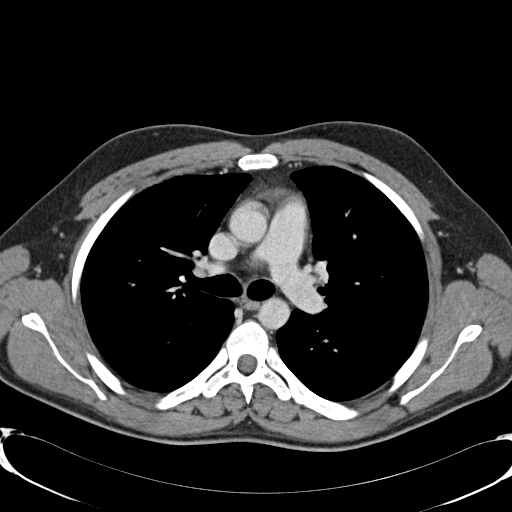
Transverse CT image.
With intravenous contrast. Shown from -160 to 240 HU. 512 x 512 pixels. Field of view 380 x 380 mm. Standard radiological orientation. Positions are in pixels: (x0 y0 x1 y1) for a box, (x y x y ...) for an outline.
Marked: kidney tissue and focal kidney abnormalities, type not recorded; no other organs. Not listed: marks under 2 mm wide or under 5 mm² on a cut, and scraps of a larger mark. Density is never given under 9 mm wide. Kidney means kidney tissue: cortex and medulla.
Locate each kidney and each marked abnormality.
The slice lies above the level of the kidneys, by about 15 cm; no kidney tissue is cut.